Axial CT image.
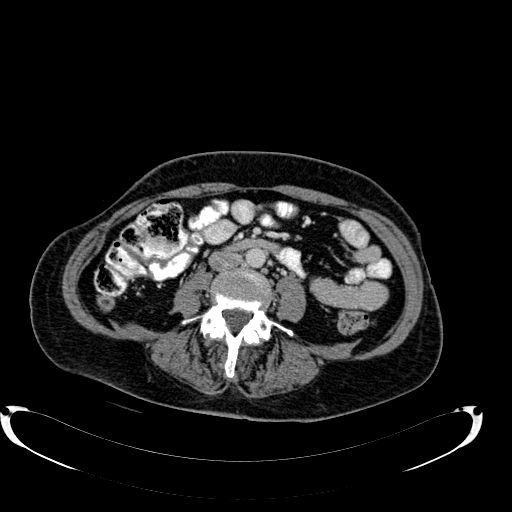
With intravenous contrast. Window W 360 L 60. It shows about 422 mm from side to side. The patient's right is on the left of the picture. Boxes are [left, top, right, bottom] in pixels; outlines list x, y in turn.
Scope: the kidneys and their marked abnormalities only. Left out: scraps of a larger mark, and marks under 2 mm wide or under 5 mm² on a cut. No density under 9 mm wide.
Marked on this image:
No kidney is on this slice, which lies less than 3 cm below the level of the kidneys.